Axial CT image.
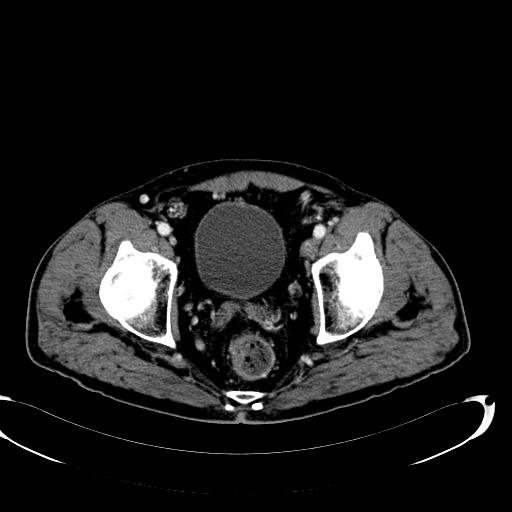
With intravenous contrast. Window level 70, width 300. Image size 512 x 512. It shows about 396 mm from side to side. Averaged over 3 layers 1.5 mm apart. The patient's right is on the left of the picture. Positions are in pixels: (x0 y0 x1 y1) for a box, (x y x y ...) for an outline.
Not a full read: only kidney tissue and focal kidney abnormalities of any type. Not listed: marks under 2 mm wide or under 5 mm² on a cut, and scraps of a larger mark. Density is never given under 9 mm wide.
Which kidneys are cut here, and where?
This slice is roughly 14 cm below the level of the kidney and shows no kidney.
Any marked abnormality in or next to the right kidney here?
No.
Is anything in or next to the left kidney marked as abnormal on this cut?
No.